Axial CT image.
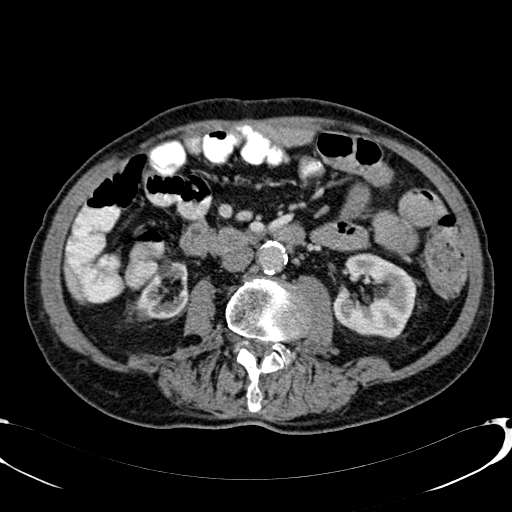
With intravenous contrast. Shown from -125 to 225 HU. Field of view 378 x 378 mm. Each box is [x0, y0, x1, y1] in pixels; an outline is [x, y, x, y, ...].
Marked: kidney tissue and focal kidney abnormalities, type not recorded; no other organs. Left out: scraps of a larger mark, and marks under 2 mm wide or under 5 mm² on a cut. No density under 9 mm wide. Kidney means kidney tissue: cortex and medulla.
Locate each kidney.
Right kidney tissue: outline [172, 262, 179, 262, 179, 264, 186, 267, 187, 303, 180, 312, 172, 317, 165, 319, 156, 319, 150, 317, 148, 309, 146, 307, 137, 308, 137, 305, 155, 273, 157, 272, 158, 275, 162, 278, 168, 276, 172, 271]. The left renal parenchyma is at [332, 251, 418, 341], cut through its interpolar region.
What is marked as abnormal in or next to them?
- Abnormality of the right kidney, posterolateral part, 1.2 x 1.2 cm, at [135, 306, 151, 324]; about 25 HU inside, lower than the kidney tissue beside it (about 110 HU).
- 1.6 x 1.1 cm abnormality of the right kidney, anterior part, at [156, 257, 174, 279]; attenuation near 5 HU, near water density, hypodense to the adjacent parenchyma (70 HU).
The left kidney shows no marked abnormality here.